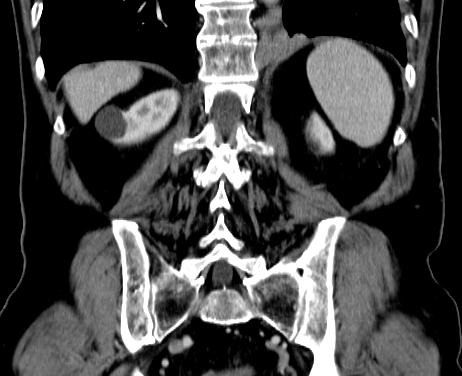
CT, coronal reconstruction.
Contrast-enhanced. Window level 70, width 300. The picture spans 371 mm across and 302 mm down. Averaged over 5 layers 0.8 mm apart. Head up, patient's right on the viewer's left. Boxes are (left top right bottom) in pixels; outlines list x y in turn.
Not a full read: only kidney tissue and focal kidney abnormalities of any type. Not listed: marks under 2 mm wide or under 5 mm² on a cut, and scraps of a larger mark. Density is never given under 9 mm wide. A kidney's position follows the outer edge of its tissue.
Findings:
Right kidney tissue: outline (163 90 175 90 179 96 178 106 169 123 143 142 133 144 118 144 113 142 112 139 114 138 120 138 126 130 127 125 121 112 127 110 133 103 140 99 155 92). The left renal parenchyma is at (305 110 337 155).
28 x 24 mm focal lesion of the right kidney, lateral part, outline (108 105 114 105 121 110 122 111 121 113 127 123 125 134 122 138 115 138 111 140 106 139 102 137 96 129 96 119 99 112); about 10 HU inside, close to water in density, darker than the nearby kidney tissue (about 120 HU).
The left kidney shows no marked focal lesion here.